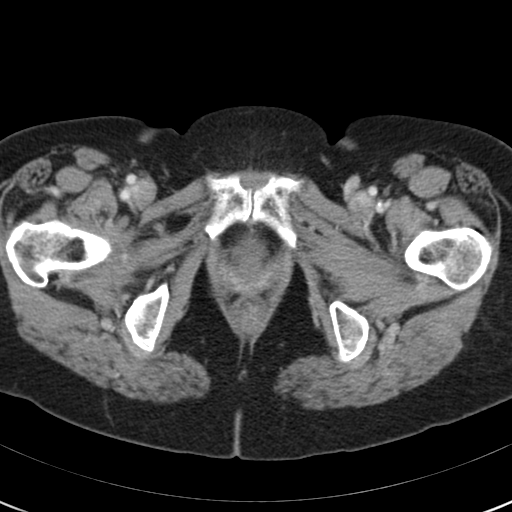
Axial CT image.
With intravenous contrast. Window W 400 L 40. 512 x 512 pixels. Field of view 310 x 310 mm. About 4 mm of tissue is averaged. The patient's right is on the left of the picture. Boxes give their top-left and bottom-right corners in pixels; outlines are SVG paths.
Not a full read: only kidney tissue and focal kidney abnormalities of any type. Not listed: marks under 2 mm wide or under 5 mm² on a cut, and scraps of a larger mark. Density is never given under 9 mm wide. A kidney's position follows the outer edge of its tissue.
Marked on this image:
The slice lies below the level of the kidneys, by roughly 23 cm; no kidney tissue is cut.